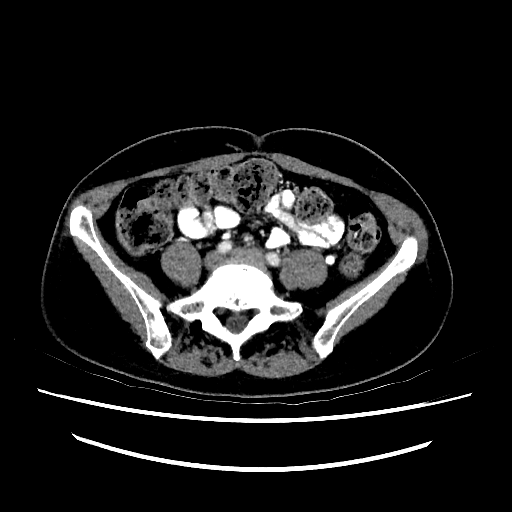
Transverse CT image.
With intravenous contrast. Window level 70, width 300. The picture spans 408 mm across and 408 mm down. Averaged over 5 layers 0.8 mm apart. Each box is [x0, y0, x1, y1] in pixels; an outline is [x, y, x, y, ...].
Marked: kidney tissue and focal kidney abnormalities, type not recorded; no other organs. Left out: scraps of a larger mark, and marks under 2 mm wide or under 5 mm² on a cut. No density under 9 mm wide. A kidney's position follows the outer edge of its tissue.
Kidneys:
This slice is roughly 6 cm below the level of the kidneys and shows no kidney.